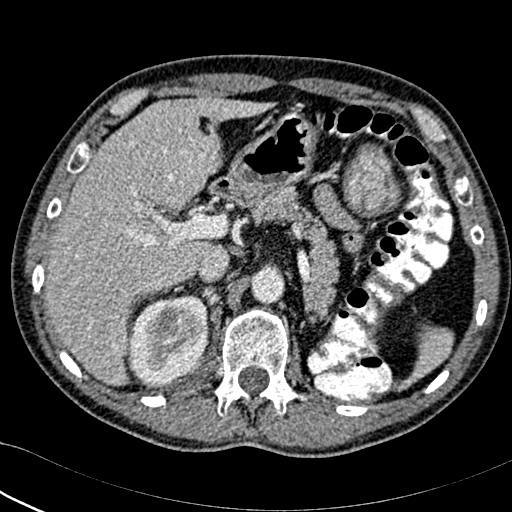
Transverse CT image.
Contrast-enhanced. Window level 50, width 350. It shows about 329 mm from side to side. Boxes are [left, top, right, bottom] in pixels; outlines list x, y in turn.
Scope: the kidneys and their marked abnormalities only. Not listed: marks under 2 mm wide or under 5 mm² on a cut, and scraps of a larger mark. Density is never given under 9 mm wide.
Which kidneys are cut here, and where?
Right kidney tissue: [129, 295, 210, 389]; the slice crosses its upper pole. No left kidney on this image.
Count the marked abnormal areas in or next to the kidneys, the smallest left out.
One.
14 x 11 mm lesion of the right kidney, anterior part, at [158, 306, 178, 327]; mean about 40 HU, hypodense to the adjacent parenchyma (105 HU).